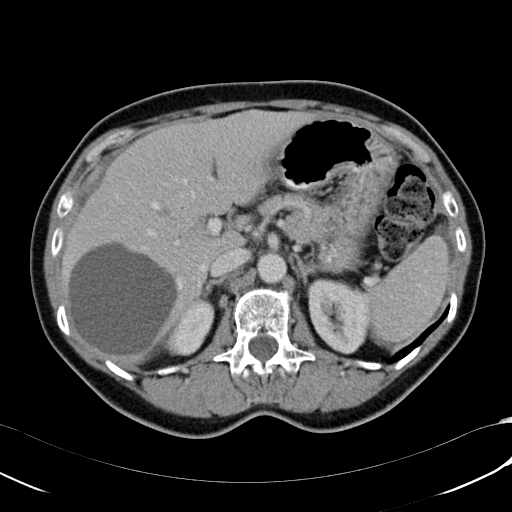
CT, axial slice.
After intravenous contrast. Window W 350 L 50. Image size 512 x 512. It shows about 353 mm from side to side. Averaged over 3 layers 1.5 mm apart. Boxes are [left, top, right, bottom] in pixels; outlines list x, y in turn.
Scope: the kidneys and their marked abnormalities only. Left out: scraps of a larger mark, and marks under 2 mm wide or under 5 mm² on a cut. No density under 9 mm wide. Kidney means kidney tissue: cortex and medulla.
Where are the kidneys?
Right kidney tissue: outline [198, 304, 208, 304, 213, 312, 213, 319, 208, 334, 207, 333, 205, 335, 201, 345, 196, 350, 187, 355, 177, 354, 170, 348, 170, 341, 187, 312], at the level of its upper pole. Left kidney tissue: outline [320, 281, 336, 282, 342, 284, 352, 291, 361, 295, 366, 301, 368, 315, 364, 339, 353, 353, 345, 354, 330, 347, 321, 337, 311, 319, 309, 309, 310, 286, 312, 288, 315, 283], cut through its upper pole.
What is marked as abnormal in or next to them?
No abnormality is recorded in either kidney on this cut.